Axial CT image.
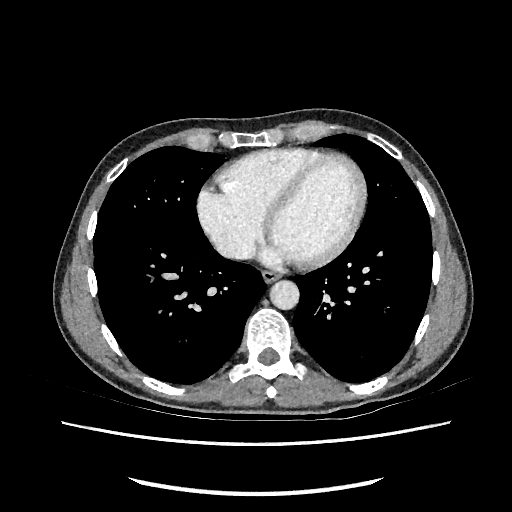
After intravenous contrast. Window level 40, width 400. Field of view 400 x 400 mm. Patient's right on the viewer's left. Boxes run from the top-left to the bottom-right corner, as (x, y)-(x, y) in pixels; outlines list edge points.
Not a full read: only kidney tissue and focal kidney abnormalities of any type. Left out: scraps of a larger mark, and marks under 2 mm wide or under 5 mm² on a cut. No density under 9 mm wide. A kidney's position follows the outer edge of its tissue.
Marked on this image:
No kidney is on this slice, which lies about 10 cm above the level of the kidneys.